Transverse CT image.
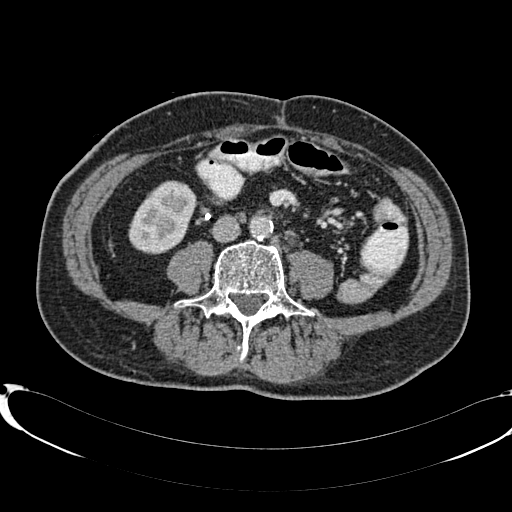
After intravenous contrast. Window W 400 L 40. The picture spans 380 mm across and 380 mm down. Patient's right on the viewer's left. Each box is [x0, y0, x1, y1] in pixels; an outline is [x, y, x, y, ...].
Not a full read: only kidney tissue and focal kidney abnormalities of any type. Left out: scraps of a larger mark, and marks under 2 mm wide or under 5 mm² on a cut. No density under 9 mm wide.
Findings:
Right kidney tissue: outline [170, 181, 185, 183, 196, 198, 194, 212, 191, 215, 185, 236, 183, 237, 181, 243, 176, 245, 174, 248, 169, 249, 166, 252, 147, 253, 140, 251, 133, 245, 131, 238, 129, 237, 129, 230, 131, 229, 133, 217, 135, 216, 139, 207, 150, 196, 150, 194, 155, 188, 162, 185, 164, 182], cut through its lower pole. The left kidney is not seen on this cut.
- Lesion of the right kidney, at [144, 191, 152, 198]; seen only at its margin on this cut.